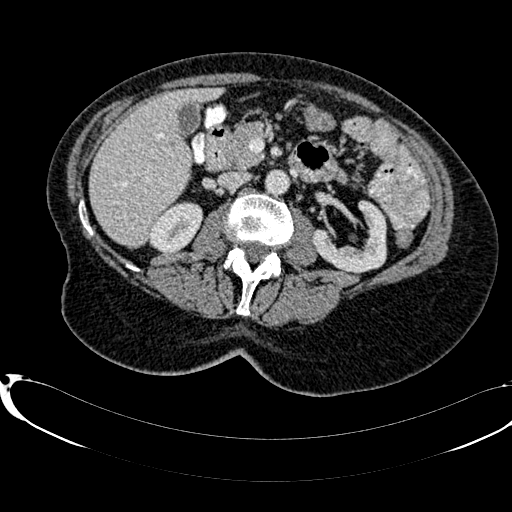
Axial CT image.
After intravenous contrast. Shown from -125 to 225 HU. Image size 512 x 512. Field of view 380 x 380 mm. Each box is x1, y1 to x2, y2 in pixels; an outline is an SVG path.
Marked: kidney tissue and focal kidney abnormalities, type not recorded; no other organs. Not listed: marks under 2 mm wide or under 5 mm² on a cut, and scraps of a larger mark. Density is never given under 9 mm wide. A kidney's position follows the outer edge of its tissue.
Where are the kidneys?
Right kidney x1=148 y1=200 x2=205 y2=254, cut through its upper pole. Left kidney tissue: x1=312 y1=199 x2=389 y2=276, at the level of its interpolar region.
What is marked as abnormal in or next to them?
No focal abnormality is marked in either kidney on this image.